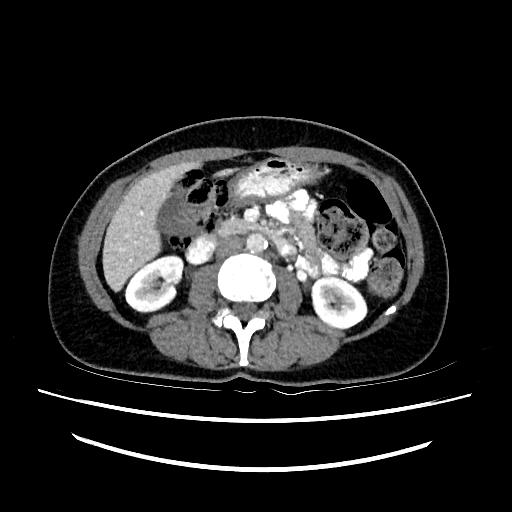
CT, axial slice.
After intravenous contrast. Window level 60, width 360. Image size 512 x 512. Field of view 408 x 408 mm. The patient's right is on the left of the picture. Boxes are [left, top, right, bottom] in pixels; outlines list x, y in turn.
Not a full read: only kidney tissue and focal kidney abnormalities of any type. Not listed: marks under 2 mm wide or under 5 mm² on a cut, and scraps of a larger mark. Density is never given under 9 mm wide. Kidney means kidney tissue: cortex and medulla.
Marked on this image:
Right kidney tissue: outline [166, 256, 178, 256, 183, 261, 183, 271, 181, 279, 177, 283, 165, 283, 166, 282, 161, 277, 160, 277, 158, 279, 160, 284, 154, 289, 159, 290, 164, 285, 174, 285, 176, 289, 176, 296, 174, 300, 157, 311, 136, 311, 131, 307, 127, 300, 125, 300, 126, 289, 130, 280, 148, 264]. Left kidney tissue: outline [328, 277, 336, 277, 348, 282, 358, 291, 365, 302, 366, 314, 364, 319, 357, 325, 349, 329, 338, 329, 330, 326, 329, 323, 322, 320, 318, 316, 314, 307, 314, 284, 316, 281]; the slice crosses its lower third.
No lesion is recorded in either kidney on this cut.